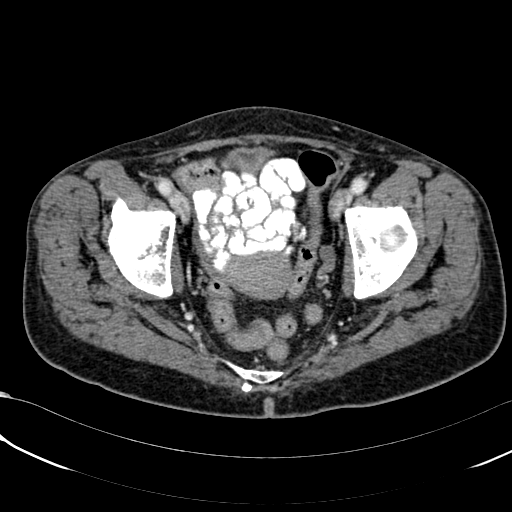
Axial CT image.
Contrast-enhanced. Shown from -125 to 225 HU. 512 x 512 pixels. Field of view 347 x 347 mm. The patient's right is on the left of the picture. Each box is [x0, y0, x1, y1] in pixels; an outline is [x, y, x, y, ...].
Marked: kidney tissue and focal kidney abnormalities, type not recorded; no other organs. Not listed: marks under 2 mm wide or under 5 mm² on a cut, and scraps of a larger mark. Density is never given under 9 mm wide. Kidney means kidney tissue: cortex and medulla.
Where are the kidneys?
The slice lies below the level of the kidneys, by about 12 cm; no kidney tissue is cut.
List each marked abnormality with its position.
None.